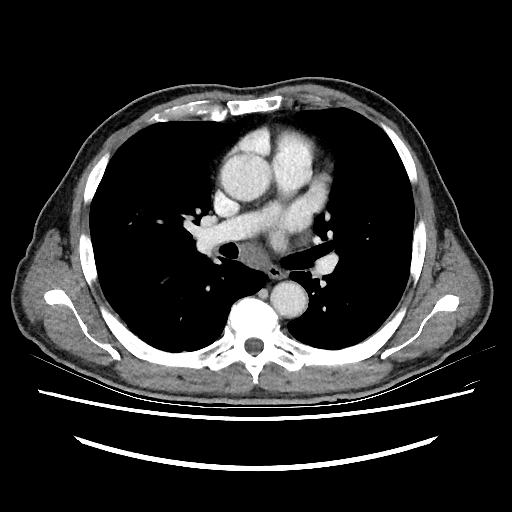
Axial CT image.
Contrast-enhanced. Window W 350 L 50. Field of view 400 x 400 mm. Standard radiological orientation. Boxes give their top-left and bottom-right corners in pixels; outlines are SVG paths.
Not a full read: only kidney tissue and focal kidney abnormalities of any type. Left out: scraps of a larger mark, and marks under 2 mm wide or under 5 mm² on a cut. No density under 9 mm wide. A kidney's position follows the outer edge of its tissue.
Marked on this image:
The slice lies above the level of the kidneys, by about 12 cm; no kidney tissue is cut.